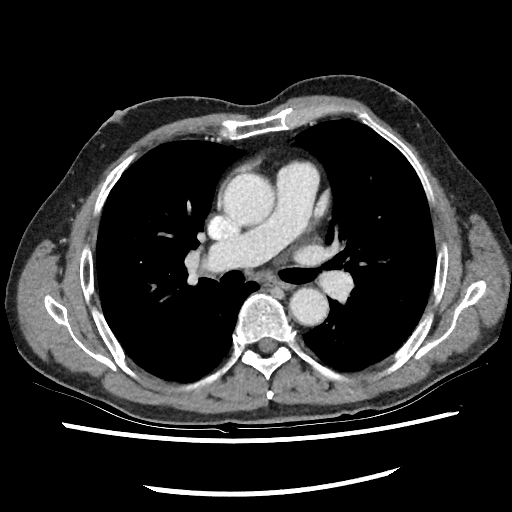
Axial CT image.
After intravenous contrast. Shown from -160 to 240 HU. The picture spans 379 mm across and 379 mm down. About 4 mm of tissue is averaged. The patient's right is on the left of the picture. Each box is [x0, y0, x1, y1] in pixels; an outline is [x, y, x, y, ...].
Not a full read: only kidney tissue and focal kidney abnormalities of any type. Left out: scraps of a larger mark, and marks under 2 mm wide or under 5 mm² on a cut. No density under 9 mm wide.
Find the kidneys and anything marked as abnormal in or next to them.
No kidney is on this slice, which lies about 16 cm above the level of the kidneys.